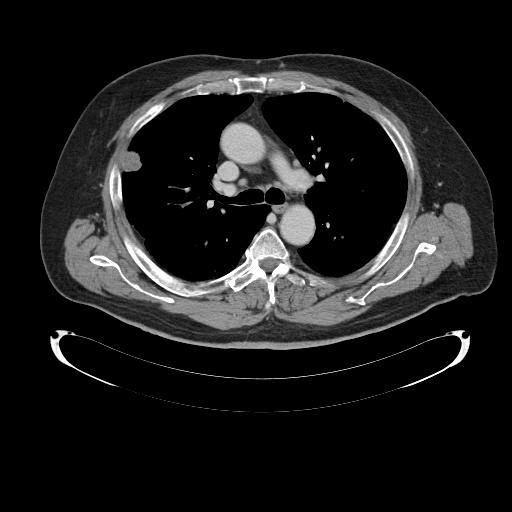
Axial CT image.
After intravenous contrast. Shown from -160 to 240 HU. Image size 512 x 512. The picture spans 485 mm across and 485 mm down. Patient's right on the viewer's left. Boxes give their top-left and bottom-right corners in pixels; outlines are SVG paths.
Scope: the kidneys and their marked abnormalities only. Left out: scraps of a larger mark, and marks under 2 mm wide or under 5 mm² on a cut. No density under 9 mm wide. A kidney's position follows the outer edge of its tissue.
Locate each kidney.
No kidney is on this slice, which lies about 17 cm above the level of the kidneys.
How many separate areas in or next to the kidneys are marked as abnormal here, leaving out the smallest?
None.